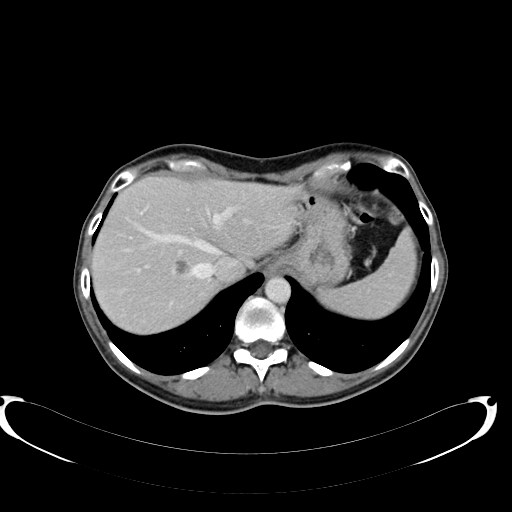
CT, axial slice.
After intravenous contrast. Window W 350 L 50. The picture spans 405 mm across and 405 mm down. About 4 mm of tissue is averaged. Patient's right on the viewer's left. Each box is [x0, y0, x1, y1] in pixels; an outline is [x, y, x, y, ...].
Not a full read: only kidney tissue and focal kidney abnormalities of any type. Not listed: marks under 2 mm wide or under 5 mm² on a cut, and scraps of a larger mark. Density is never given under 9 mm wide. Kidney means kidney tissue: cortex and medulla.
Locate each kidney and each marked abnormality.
The slice lies above the level of the kidney, by less than 3 cm; no kidney tissue is cut.